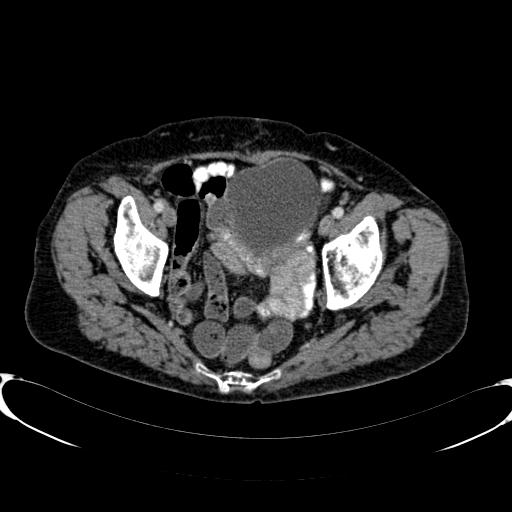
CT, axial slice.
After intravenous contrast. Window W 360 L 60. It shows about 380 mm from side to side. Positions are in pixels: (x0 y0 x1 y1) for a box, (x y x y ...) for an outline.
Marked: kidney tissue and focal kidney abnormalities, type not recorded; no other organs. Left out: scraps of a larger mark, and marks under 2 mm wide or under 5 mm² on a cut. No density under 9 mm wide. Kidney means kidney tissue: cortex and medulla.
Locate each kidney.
No kidney is on this slice, which lies about 10 cm below the level of the kidney.
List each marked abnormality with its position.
None.